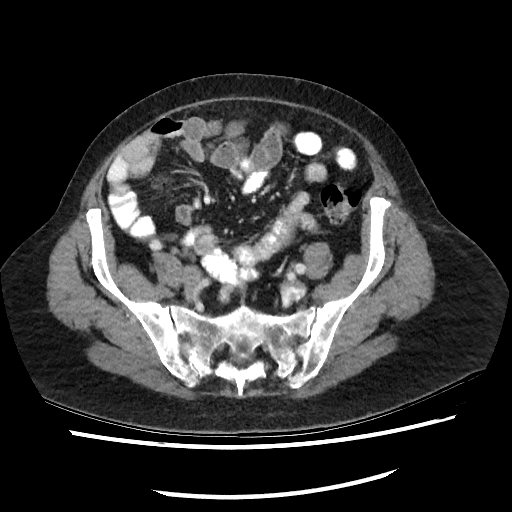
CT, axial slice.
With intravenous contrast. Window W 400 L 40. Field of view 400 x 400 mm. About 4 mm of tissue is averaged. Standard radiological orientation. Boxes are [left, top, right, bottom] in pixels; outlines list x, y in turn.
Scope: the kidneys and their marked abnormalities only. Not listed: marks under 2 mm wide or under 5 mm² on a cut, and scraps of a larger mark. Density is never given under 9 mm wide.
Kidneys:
The slice lies below the level of the kidneys, by about 6 cm; no kidney tissue is cut.